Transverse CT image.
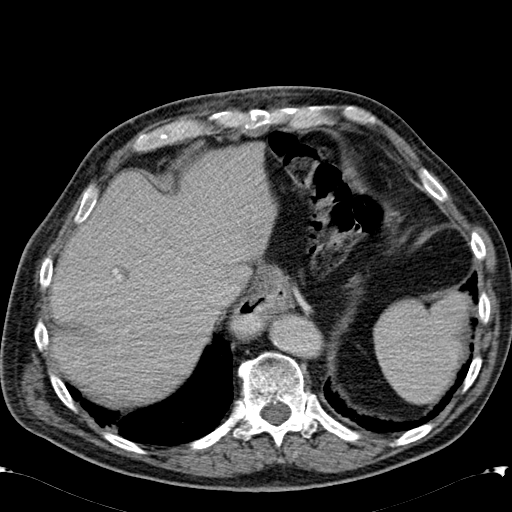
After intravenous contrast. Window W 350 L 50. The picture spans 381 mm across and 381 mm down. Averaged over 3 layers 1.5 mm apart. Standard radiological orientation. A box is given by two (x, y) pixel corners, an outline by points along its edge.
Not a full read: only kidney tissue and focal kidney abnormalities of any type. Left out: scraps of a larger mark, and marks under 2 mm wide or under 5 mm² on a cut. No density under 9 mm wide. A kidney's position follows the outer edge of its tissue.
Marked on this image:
This slice is roughly 3 cm above the level of the kidneys and shows no kidney.